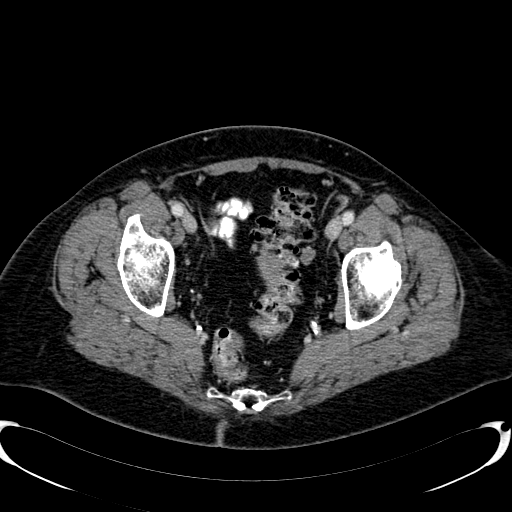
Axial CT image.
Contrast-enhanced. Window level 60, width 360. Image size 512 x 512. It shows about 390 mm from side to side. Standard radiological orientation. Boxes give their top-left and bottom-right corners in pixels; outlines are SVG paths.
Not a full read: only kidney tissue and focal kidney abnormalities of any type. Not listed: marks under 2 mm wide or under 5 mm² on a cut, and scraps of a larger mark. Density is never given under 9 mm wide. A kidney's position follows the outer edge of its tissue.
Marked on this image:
The slice lies below the level of the kidney, by about 13 cm; no kidney tissue is cut.